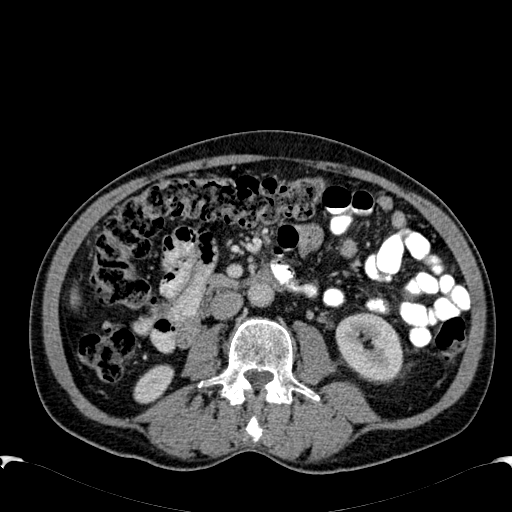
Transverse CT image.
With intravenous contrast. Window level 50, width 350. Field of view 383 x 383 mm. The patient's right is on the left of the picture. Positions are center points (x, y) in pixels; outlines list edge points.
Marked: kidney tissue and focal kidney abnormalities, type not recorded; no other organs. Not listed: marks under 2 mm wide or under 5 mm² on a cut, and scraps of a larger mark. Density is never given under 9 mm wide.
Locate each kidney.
Right kidney tissue: outline (158, 365) (167, 365) (173, 371) (173, 378) (167, 390) (162, 396) (151, 403) (138, 404) (134, 399) (134, 389) (137, 382) (145, 372); the slice crosses its lower pole. Left kidney tissue: outline (356, 314) (372, 314) (380, 317) (389, 324) (395, 331) (401, 344) (403, 363) (393, 378) (389, 380) (375, 380) (367, 377) (352, 367) (344, 358) (338, 345) (337, 327) (343, 320) (349, 316) (354, 316), at the level of its lower pole.
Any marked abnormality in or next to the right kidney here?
No. No focal abnormality is marked in the right kidney on this image.
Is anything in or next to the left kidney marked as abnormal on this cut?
No. The left kidney shows no marked focal lesion here.